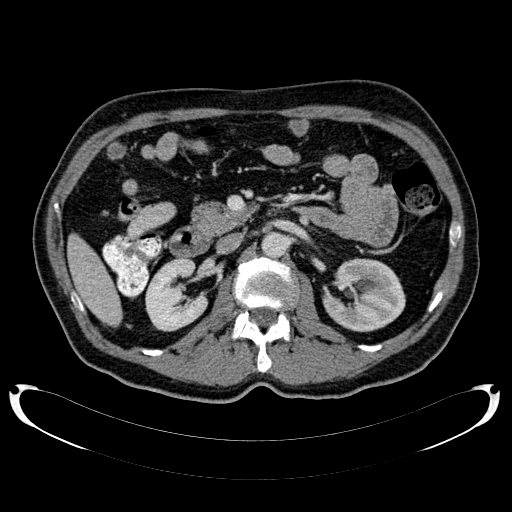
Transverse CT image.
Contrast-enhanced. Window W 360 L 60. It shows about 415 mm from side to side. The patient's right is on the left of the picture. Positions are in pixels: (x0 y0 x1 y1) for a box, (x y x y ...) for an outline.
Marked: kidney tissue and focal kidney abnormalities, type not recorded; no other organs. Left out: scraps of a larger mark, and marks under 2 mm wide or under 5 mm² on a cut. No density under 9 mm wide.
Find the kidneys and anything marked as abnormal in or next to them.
The right renal parenchyma is at (143 256 209 333), cut through its middle third. Left kidney (320 257 407 334), at the level of its middle third.
No focal abnormality is marked in the left kidney on this image.